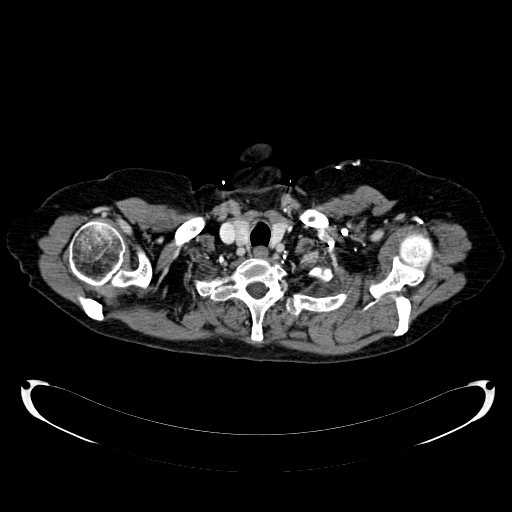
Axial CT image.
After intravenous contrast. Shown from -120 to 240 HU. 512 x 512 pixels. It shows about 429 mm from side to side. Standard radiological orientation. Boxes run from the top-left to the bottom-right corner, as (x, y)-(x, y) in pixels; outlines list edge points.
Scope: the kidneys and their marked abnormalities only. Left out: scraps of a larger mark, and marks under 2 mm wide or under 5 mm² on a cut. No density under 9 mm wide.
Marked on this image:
No kidney is on this slice, which lies about 24 cm above the level of the kidney.